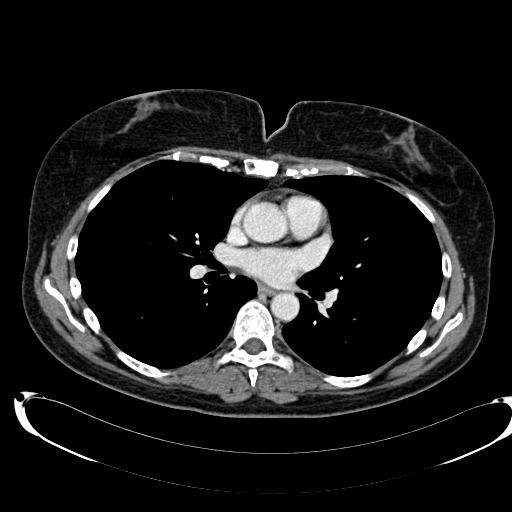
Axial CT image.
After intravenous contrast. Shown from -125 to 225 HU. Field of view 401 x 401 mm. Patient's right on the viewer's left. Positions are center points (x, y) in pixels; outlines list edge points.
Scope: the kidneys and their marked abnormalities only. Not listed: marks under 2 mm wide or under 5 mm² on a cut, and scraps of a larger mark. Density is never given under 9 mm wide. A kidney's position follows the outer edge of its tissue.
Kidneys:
The slice lies above the level of the kidneys, by roughly 14 cm; no kidney tissue is cut.